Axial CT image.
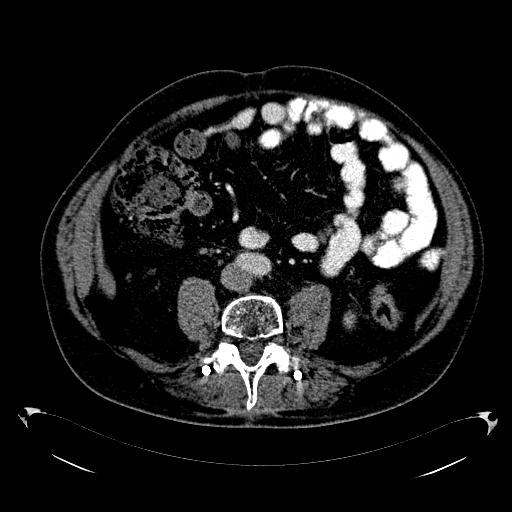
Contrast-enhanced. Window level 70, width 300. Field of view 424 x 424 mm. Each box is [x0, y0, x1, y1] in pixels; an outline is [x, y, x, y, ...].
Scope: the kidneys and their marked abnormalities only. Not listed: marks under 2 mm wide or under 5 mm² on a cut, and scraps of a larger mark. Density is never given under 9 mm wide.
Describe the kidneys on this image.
This slice is less than 3 cm below the level of the kidney and shows no kidney.